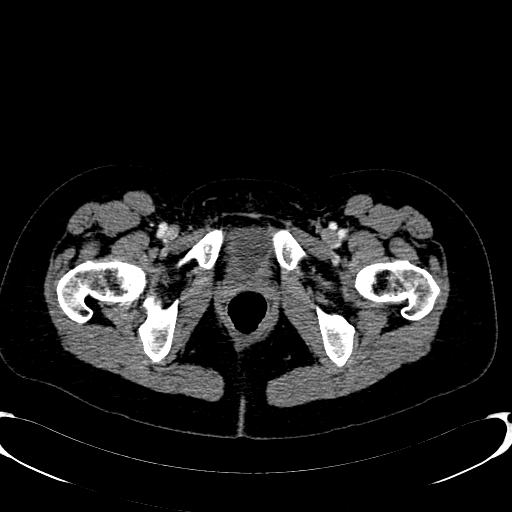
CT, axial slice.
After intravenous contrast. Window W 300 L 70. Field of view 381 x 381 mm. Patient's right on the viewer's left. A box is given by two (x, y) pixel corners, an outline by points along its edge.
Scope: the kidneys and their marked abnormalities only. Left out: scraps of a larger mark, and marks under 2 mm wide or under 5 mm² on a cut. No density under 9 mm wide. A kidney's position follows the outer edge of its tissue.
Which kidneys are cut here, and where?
No kidney is on this slice, which lies about 20 cm below the level of the kidneys.
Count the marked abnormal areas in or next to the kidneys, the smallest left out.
None.